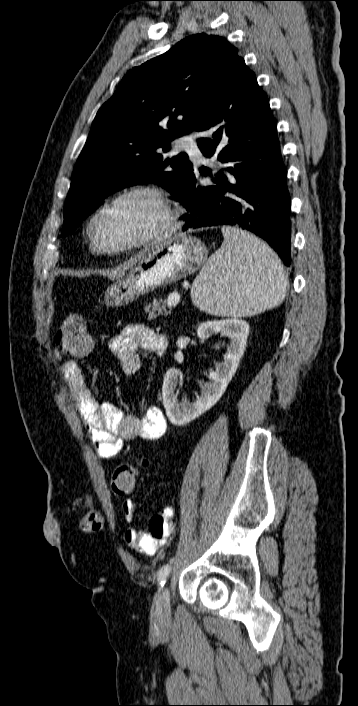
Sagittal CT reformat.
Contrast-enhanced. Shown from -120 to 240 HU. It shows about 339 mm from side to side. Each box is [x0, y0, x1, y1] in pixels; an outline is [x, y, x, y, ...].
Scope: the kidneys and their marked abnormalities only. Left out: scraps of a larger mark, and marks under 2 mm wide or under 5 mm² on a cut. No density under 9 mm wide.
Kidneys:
Left kidney [160, 317, 251, 428].